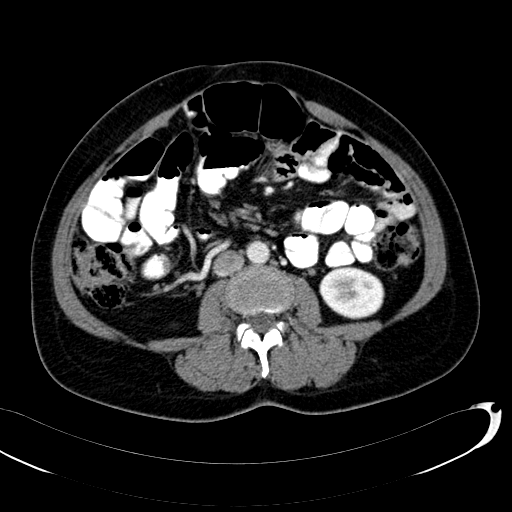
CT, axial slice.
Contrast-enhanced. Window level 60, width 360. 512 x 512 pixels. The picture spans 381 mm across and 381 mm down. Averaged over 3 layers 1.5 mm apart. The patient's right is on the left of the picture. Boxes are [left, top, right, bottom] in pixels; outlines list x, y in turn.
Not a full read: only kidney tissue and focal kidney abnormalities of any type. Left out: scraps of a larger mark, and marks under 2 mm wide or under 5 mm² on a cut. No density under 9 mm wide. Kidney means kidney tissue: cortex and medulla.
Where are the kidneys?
This cut lies at the very end of the right kidney. Left kidney [318, 266, 385, 320], cut through its lower third.
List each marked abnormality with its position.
The left kidney shows no marked lesion here.